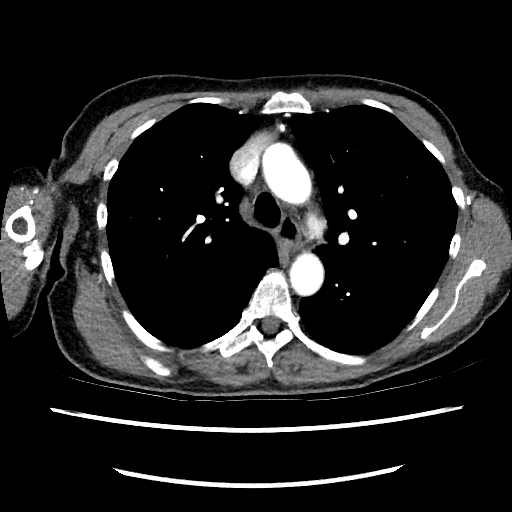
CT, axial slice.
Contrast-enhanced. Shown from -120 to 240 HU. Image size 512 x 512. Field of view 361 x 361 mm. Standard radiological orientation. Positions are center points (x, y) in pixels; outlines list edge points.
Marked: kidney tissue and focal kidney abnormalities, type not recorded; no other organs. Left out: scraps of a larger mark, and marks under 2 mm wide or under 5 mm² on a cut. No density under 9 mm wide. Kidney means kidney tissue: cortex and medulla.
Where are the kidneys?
No kidney is on this slice, which lies roughly 14 cm above the level of the kidneys.
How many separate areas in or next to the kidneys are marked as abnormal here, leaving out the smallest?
None.